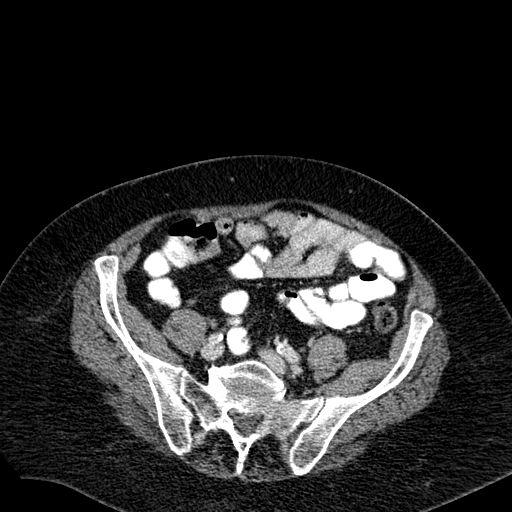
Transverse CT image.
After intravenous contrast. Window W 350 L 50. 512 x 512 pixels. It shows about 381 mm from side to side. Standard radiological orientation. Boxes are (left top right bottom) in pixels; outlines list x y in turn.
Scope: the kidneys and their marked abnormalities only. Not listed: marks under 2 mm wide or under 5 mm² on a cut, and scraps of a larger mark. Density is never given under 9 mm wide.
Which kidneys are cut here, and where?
No kidney is on this slice, which lies about 7 cm below the level of the kidneys.
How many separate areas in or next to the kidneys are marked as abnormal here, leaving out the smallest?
None.